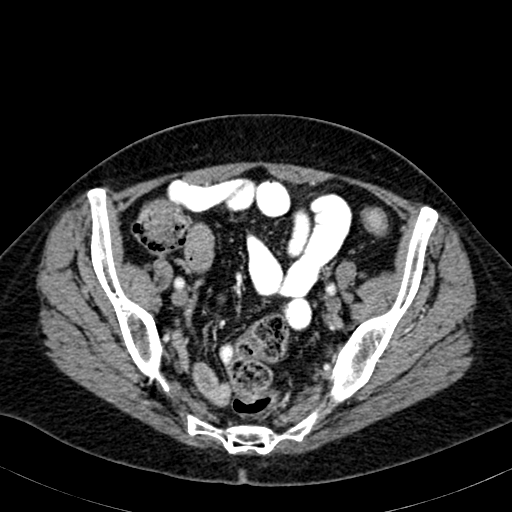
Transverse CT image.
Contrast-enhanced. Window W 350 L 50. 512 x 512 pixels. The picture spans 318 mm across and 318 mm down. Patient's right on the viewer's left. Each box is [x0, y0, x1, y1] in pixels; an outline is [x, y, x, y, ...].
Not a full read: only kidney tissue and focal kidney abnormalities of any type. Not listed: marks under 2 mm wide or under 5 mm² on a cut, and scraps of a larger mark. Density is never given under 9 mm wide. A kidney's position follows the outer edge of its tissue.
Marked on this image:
The slice lies below the level of the kidneys, by roughly 12 cm; no kidney tissue is cut.